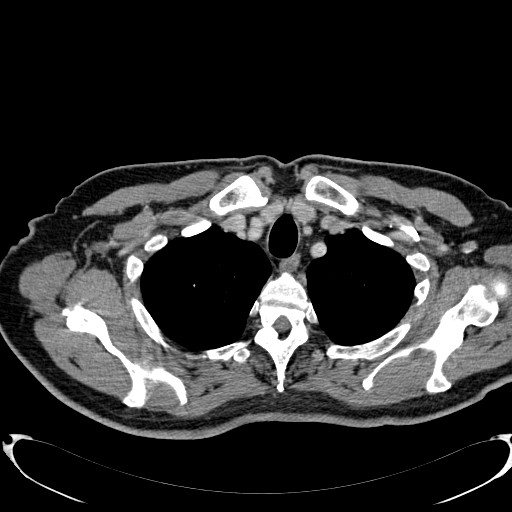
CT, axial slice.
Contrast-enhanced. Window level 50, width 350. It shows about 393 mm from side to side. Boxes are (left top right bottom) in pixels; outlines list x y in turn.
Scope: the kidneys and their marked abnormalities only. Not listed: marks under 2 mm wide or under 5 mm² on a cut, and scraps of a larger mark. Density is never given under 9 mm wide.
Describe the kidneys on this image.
This slice is about 26 cm above the level of the kidneys and shows no kidney.